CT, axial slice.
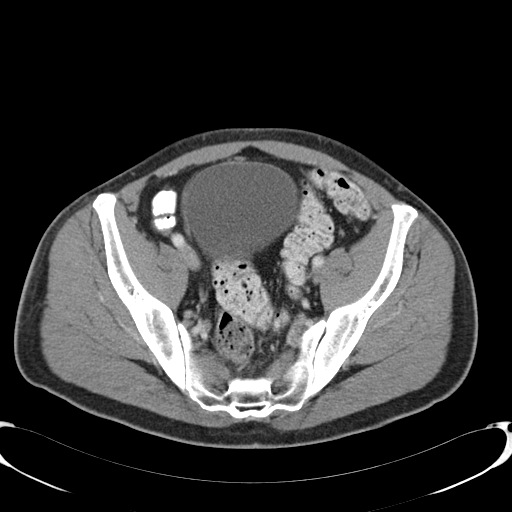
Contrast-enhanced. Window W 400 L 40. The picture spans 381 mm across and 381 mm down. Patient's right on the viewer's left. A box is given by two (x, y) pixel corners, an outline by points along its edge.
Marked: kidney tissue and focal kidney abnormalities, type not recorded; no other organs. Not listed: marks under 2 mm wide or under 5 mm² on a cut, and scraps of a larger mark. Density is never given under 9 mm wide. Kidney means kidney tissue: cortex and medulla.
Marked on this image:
No kidney is on this slice, which lies roughly 13 cm below the level of the kidneys.